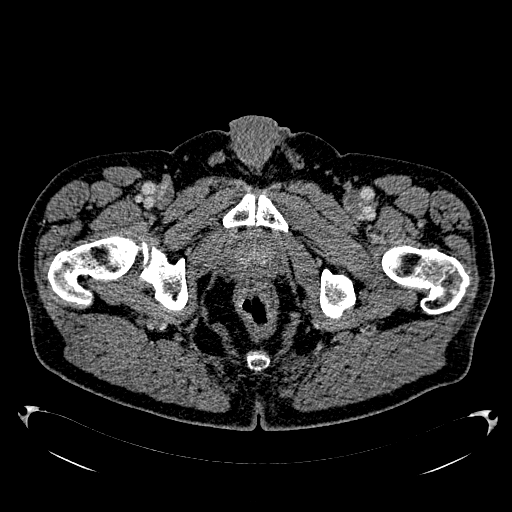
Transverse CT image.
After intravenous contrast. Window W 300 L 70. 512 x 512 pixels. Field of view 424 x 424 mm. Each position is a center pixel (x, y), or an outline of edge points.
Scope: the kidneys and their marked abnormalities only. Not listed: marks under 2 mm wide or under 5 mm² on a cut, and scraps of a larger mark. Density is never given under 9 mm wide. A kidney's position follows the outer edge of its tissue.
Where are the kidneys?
The slice lies below the level of the kidney, by roughly 21 cm; no kidney tissue is cut.
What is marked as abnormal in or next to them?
None.